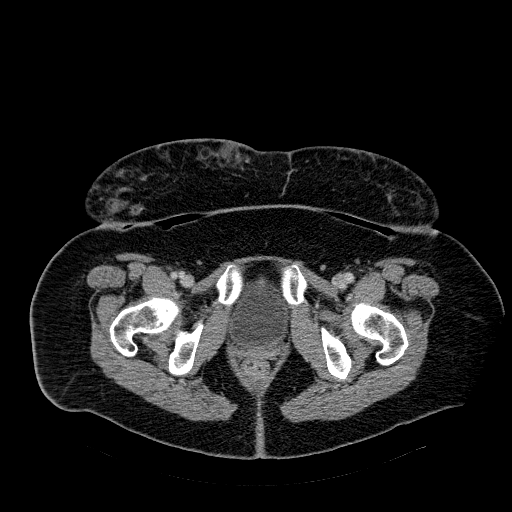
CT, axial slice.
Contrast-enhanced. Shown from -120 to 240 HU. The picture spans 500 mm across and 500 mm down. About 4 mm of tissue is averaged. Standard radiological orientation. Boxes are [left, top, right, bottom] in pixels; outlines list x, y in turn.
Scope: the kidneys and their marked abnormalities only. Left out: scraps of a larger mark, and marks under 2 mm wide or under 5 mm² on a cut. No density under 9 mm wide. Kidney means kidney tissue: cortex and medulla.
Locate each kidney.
No kidney is on this slice, which lies about 23 cm below the level of the kidneys.
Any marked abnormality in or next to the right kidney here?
No.
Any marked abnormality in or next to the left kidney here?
No.